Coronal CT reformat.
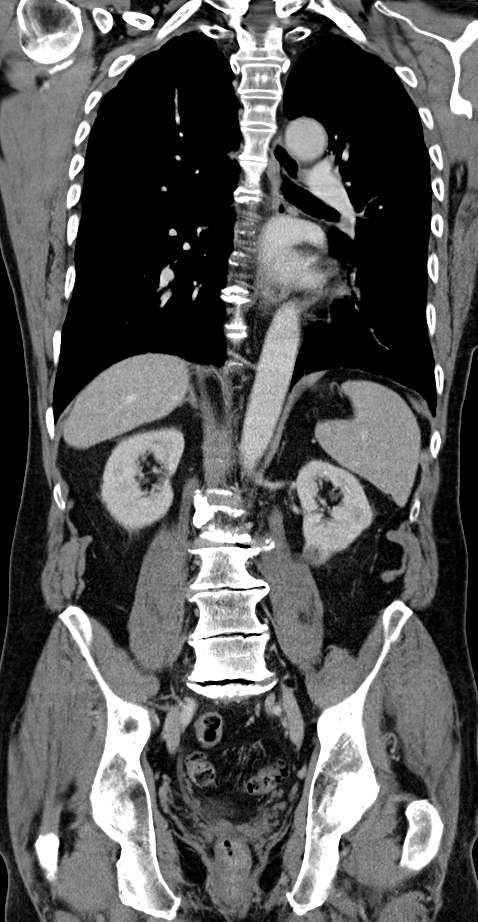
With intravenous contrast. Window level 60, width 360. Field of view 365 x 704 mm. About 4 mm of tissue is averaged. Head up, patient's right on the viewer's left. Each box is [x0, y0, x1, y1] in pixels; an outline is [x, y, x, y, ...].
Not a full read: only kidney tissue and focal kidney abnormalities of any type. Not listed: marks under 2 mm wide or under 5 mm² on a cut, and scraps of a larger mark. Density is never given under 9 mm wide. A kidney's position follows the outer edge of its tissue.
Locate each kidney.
Right kidney tissue: outline [164, 428, 175, 428, 180, 431, 184, 439, 184, 450, 182, 452, 179, 464, 175, 472, 172, 475, 167, 476, 162, 469, 162, 465, 156, 459, 155, 453, 150, 451, 139, 460, 136, 477, 140, 482, 142, 489, 147, 493, 150, 492, 155, 485, 157, 485, 163, 479, 167, 478, 172, 489, 172, 501, 164, 516, 159, 520, 152, 524, 131, 530, 122, 525, 111, 514, 103, 499, 102, 486, 104, 481, 104, 472, 114, 449, 124, 439, 135, 434, 161, 430]. Left kidney tissue: outline [311, 460, 326, 461, 346, 470, 354, 476, 361, 484, 373, 514, 371, 524, 347, 548, 331, 554, 330, 548, 332, 546, 330, 544, 318, 541, 307, 544, 303, 532, 304, 511, 298, 496, 296, 480, 303, 466].
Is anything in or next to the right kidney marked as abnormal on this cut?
No. The right kidney shows no marked lesion here.
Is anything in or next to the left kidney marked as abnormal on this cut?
Yes. 24 mm lesion of the left kidney, medial part, at [302, 540, 333, 567]; mean about 70 HU, darker than the nearby kidney tissue (about 120 HU).